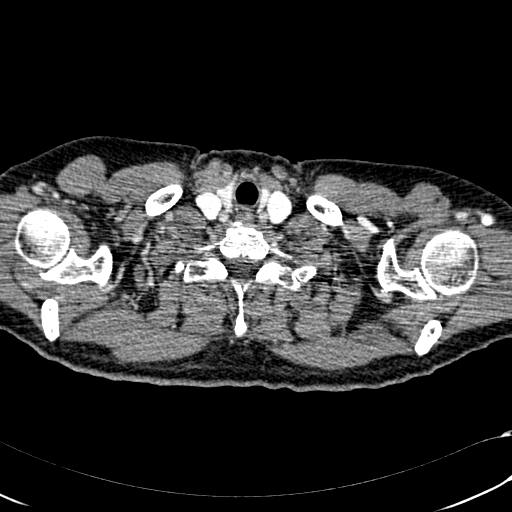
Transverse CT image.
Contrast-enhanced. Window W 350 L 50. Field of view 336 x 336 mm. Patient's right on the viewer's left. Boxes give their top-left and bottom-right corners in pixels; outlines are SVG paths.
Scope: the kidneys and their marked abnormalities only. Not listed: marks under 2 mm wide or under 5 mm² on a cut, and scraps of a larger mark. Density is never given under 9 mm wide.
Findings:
This slice is roughly 27 cm above the level of the kidneys and shows no kidney.